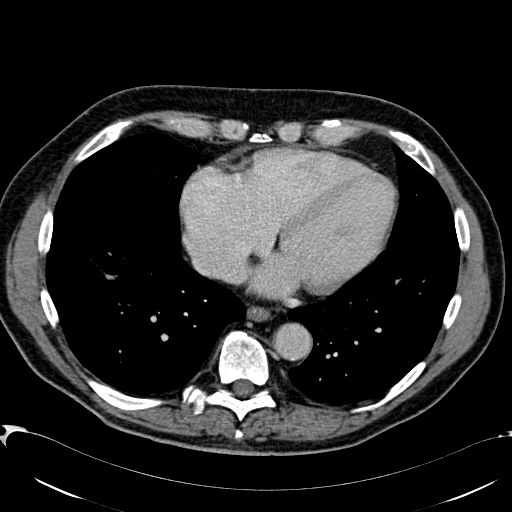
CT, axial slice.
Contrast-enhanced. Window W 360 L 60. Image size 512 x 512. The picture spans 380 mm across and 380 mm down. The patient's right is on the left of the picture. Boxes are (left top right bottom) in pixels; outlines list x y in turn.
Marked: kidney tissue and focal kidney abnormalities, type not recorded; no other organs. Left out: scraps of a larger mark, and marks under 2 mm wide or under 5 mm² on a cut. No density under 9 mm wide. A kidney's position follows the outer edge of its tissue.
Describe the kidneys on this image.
The slice lies above the level of the kidney, by about 9 cm; no kidney tissue is cut.